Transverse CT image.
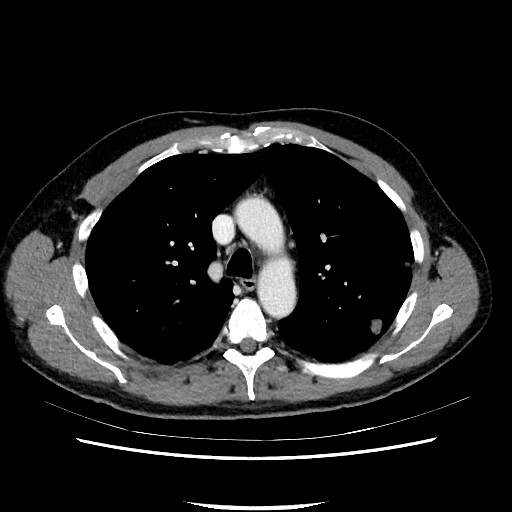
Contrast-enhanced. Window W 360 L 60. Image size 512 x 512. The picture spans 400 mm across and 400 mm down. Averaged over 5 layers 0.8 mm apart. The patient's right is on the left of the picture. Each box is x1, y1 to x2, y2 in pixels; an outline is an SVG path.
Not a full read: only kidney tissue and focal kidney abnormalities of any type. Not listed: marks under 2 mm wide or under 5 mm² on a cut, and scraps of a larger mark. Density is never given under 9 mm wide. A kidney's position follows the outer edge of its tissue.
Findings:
This slice is roughly 18 cm above the level of the kidneys and shows no kidney.